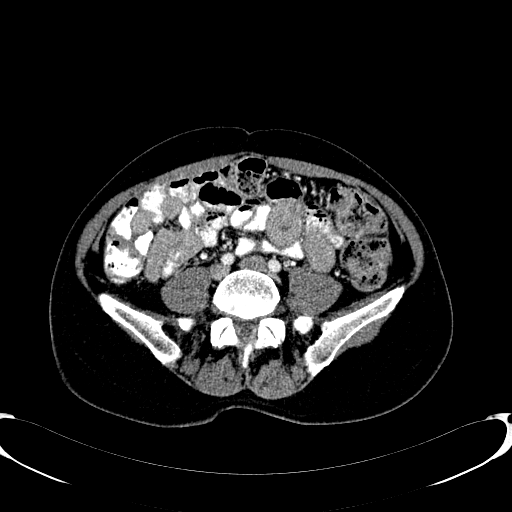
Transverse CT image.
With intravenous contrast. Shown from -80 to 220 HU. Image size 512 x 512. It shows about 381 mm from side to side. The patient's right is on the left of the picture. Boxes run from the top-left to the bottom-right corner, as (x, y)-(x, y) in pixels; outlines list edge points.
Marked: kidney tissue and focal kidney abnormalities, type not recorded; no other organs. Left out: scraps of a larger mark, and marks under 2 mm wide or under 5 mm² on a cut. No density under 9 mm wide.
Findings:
No kidney is on this slice, which lies roughly 5 cm below the level of the kidneys.